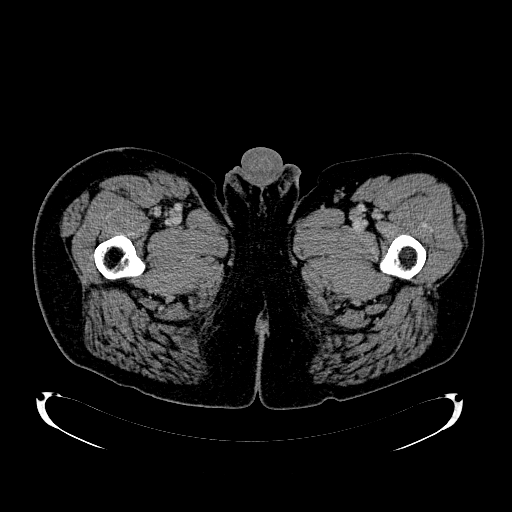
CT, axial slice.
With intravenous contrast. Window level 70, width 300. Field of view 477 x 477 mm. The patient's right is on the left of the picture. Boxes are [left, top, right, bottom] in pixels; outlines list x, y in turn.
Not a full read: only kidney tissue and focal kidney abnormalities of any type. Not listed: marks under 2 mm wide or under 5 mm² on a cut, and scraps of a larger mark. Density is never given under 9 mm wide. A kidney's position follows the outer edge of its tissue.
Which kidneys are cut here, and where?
The slice lies below the level of the kidneys, by about 28 cm; no kidney tissue is cut.
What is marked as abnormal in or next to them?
None.